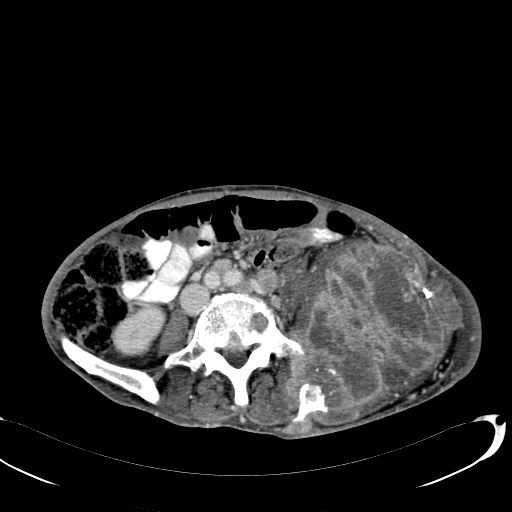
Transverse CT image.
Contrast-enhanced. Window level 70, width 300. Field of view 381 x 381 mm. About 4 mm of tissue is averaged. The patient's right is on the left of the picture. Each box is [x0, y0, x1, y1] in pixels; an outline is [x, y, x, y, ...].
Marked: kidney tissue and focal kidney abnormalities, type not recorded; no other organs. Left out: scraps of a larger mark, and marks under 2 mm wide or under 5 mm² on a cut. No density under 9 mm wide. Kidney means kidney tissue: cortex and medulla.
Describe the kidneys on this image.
Right kidney tissue: [112, 306, 167, 356]; the slice crosses its lower pole. The left kidney is not seen on this cut.
The right kidney shows no marked focal abnormality here.